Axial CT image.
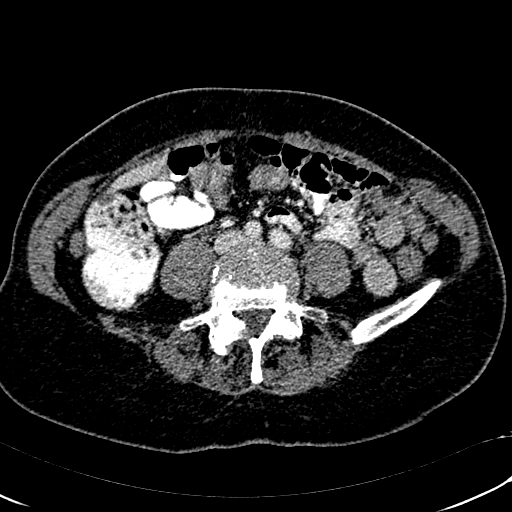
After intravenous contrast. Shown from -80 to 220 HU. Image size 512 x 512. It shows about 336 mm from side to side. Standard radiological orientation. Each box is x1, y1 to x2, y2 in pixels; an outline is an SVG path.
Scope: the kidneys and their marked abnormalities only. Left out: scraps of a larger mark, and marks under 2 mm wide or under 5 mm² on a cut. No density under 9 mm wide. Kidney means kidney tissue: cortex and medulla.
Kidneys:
The slice lies below the level of the kidneys, by less than 3 cm; no kidney tissue is cut.